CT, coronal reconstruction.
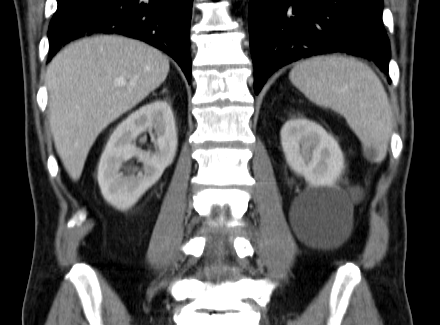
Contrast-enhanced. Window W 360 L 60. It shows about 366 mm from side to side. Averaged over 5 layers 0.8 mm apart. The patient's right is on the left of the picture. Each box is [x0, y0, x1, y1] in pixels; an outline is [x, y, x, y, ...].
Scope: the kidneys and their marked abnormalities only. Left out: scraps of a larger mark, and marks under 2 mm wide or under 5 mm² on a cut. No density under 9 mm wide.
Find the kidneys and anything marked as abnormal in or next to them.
The right renal parenchyma is at [95, 98, 180, 212]. Left kidney tissue: [278, 117, 346, 191].
Abnormality of the left kidney, 68 x 57 mm, outline [356, 184, 360, 185, 363, 188, 364, 198, 362, 202, 356, 204, 354, 207, 353, 232, 348, 240, 338, 249, 332, 251, 319, 250, 303, 244, 293, 232, 289, 219, 290, 208, 298, 194, 308, 187, 335, 187, 339, 189, 344, 189, 347, 185]; about 5 HU inside, near water density, hypodense to the adjacent parenchyma (115 HU).
The right kidney shows no marked abnormality here.